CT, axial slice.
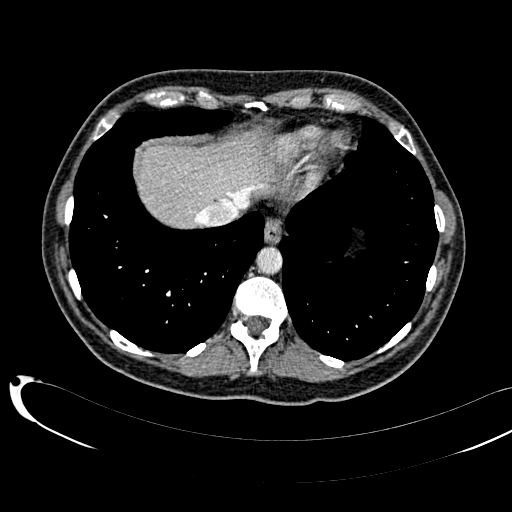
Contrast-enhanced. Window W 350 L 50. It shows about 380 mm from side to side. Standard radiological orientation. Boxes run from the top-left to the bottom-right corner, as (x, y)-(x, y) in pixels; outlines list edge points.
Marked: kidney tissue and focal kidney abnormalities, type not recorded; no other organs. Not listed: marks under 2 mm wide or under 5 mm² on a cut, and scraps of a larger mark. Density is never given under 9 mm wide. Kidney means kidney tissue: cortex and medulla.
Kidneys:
This slice is about 4 cm above the level of the kidneys and shows no kidney.